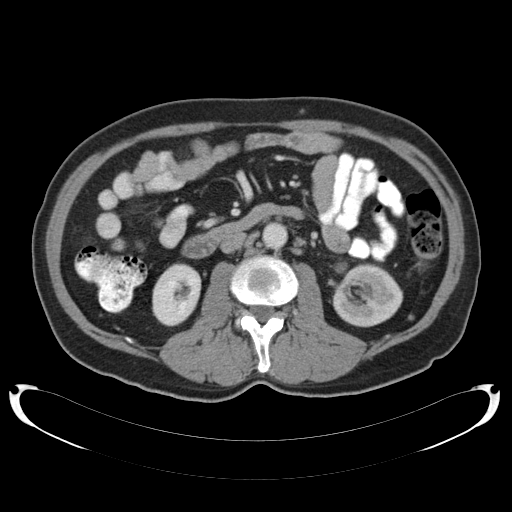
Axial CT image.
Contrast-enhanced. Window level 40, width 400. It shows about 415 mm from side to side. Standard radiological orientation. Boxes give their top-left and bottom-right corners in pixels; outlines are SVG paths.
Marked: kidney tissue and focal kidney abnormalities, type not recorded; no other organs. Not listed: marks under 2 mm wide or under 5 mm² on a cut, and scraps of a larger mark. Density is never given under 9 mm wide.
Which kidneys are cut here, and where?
Right kidney tissue: outline M174 265H188L193 270H195L201 279V290L199 293L198 302H196L190 315L185 320L175 324L177 325L168 326L166 325V323L160 321L158 317L155 315L154 289L155 285L158 283L160 276L171 266Z, cut through its lower pole. Left kidney tissue: outline M364 264L379 266L380 268L387 271L396 281V283L402 291L401 306L398 308L394 315L389 320L368 327L355 326L354 324L344 321L338 315L333 305L334 292L336 291L338 285L342 282L345 275L348 273V271L354 268L355 266Z.
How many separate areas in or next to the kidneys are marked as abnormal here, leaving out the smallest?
None to list on this cut.
The right kidney shows no marked abnormality here.